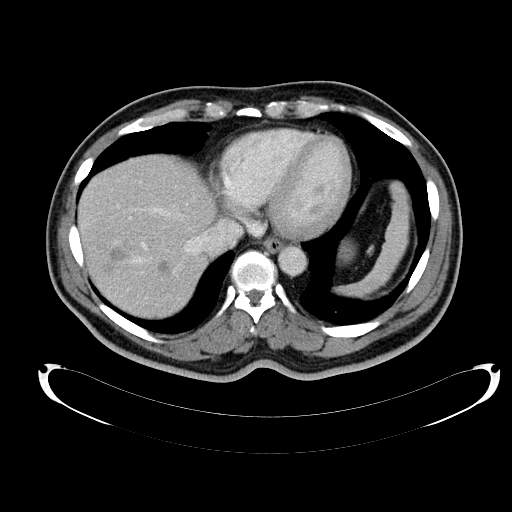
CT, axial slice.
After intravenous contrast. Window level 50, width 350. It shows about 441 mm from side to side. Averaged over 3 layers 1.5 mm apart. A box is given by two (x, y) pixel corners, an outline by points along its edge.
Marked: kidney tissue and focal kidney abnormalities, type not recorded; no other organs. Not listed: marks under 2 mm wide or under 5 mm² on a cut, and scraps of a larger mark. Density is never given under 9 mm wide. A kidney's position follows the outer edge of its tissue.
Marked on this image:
No kidney is on this slice, which lies about 5 cm above the level of the kidneys.